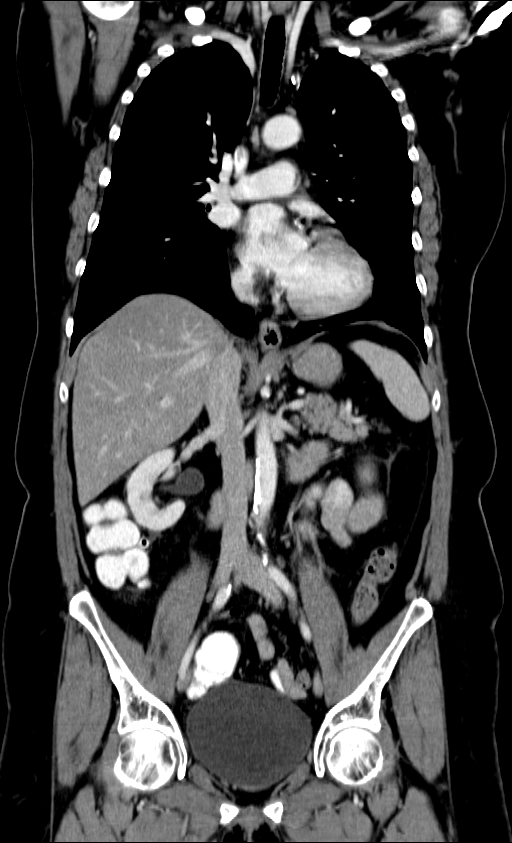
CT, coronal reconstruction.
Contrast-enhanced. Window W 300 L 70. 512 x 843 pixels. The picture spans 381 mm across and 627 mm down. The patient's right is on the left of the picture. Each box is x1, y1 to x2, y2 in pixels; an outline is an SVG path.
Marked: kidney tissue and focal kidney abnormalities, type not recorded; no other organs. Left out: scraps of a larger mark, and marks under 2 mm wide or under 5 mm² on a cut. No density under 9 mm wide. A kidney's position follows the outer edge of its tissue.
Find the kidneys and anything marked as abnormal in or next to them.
Right kidney x1=125 y1=447 x2=188 y2=533. Left kidney tissue: x1=360 y1=466 x2=374 y2=484.
The left kidney shows no marked focal lesion here.